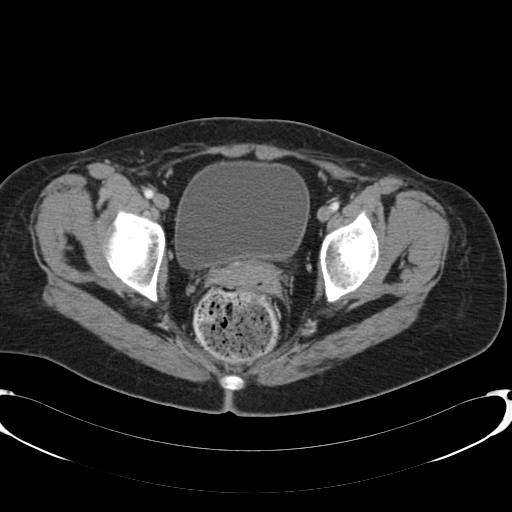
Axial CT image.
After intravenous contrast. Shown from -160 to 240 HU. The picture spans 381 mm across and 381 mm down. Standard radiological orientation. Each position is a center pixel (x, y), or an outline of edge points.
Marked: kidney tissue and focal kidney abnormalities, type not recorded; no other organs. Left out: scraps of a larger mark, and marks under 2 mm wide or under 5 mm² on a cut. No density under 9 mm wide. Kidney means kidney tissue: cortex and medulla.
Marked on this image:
This slice is roughly 14 cm below the level of the kidneys and shows no kidney.